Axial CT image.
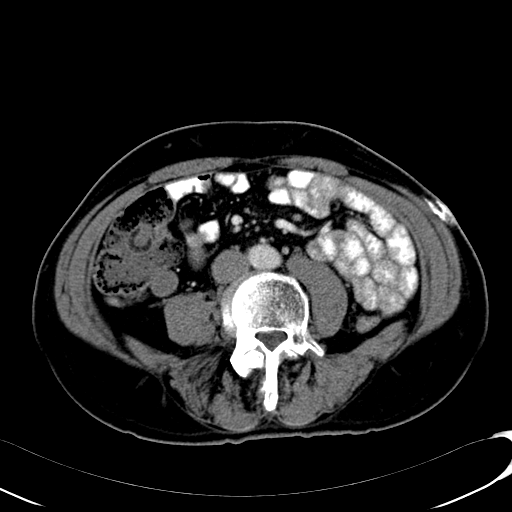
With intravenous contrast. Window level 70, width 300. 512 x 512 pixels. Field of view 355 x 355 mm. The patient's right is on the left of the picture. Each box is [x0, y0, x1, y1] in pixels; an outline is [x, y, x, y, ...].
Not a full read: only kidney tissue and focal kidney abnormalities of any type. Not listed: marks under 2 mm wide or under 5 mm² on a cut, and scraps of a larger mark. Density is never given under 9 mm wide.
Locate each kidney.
The slice lies below the level of the kidneys, by less than 3 cm; no kidney tissue is cut.
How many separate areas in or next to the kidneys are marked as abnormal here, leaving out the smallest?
None.